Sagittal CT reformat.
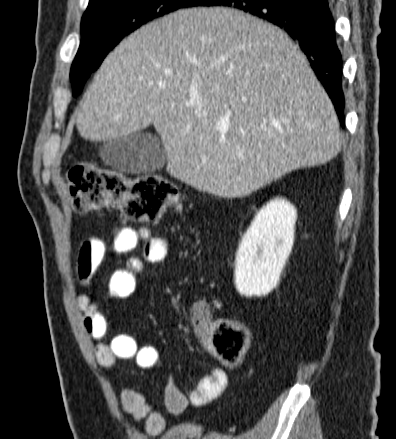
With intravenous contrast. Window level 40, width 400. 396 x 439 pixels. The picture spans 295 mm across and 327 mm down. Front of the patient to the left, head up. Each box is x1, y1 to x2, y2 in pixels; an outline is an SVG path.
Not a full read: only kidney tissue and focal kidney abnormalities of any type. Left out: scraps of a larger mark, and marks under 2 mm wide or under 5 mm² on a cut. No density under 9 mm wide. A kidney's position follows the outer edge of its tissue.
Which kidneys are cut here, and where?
Right kidney x1=234 y1=200 x2=299 y2=298.
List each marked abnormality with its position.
The right kidney shows no marked focal lesion here.